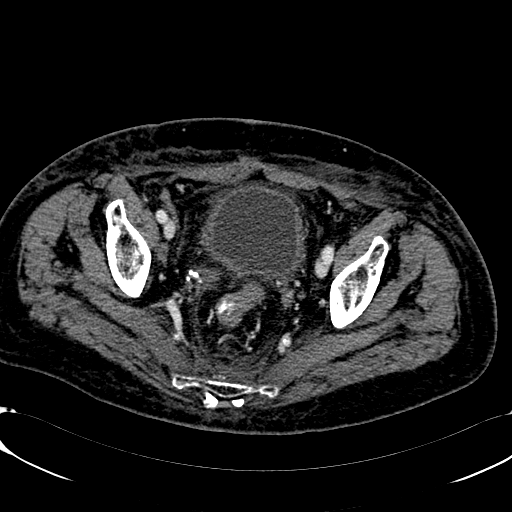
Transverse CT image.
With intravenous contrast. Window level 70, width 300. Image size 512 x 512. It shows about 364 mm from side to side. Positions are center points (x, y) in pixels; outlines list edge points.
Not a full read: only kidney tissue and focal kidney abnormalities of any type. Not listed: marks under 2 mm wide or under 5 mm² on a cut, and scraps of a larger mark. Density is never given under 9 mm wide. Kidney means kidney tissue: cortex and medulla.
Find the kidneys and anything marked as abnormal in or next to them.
This slice is about 11 cm below the level of the kidneys and shows no kidney.